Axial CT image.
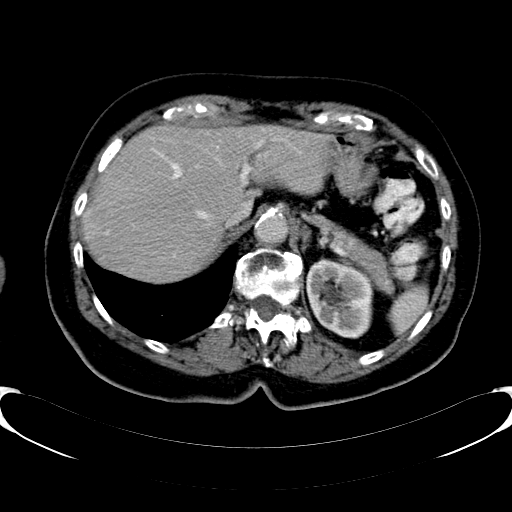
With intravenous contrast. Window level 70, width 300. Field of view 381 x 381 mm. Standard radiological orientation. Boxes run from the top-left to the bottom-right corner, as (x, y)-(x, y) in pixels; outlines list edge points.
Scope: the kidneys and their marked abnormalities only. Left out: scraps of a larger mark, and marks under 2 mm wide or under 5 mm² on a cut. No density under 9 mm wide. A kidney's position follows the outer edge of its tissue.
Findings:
No right kidney on this image. Left kidney tissue: outline (321, 260) (329, 260) (341, 267) (351, 267) (352, 269) (361, 272) (371, 285) (372, 298) (370, 304) (370, 326) (369, 329) (362, 336) (357, 338) (341, 337) (337, 334) (337, 332) (322, 326) (310, 307) (308, 294) (306, 292) (307, 274) (310, 269) (314, 265) (319, 263), at the level of its upper pole.